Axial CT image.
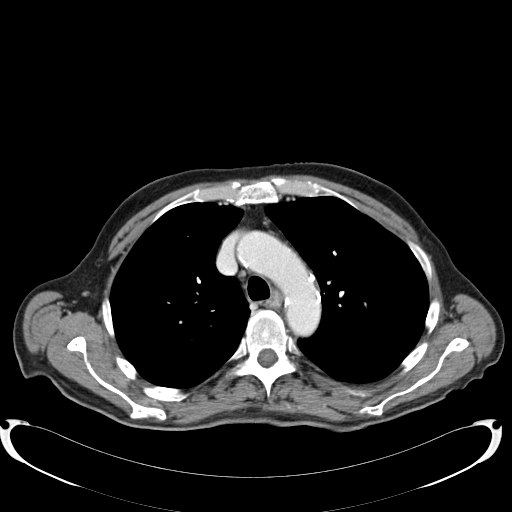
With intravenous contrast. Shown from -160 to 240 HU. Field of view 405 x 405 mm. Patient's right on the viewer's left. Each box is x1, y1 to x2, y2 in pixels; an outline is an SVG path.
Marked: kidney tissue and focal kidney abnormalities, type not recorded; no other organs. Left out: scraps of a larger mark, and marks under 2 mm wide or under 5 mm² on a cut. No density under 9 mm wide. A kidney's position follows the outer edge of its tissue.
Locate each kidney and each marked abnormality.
No kidney is on this slice, which lies about 21 cm above the level of the kidney.